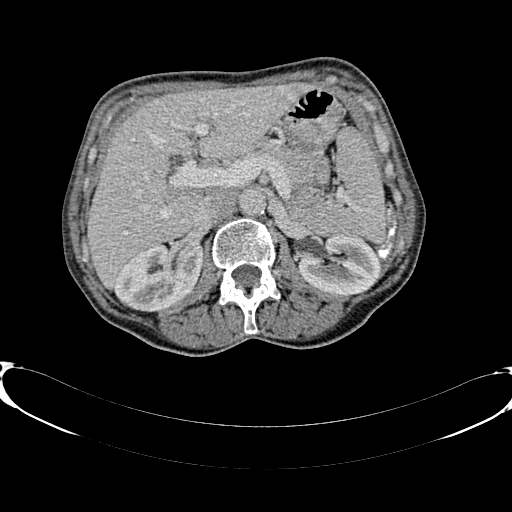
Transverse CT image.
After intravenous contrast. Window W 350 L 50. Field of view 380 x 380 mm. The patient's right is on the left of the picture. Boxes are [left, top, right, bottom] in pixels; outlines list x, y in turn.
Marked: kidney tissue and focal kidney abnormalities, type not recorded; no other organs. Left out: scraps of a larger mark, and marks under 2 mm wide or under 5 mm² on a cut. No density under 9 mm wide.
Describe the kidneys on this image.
The right renal parenchyma is at [113, 244, 205, 313]; the slice crosses its middle third. The left renal parenchyma is at [297, 234, 383, 300], at the level of its middle third.
Right renal focal lesion, at [133, 288, 157, 304]; seen only at its margin on this cut.
No focal lesion is recorded in the left kidney on this cut.